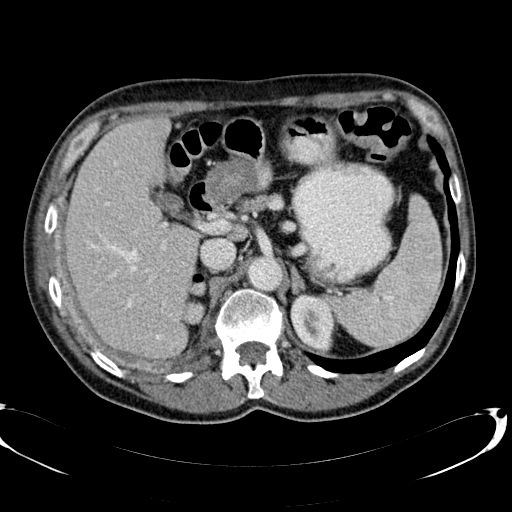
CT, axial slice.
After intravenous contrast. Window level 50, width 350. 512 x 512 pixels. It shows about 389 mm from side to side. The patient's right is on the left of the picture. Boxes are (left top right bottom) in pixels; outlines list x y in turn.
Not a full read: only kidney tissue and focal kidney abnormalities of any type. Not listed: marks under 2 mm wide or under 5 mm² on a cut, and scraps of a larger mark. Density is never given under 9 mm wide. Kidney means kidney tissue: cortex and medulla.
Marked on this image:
The right kidney is not seen on this cut. Left kidney tissue: outline (300 296 317 297 318 299 325 301 328 304 330 314 333 317 334 328 332 334 332 346 325 354 320 353 318 350 313 349 311 346 304 344 301 341 301 339 297 336 294 325 292 324 291 311 292 305 294 304 297 297), at the level of its upper third.
The left kidney shows no marked focal abnormality here.